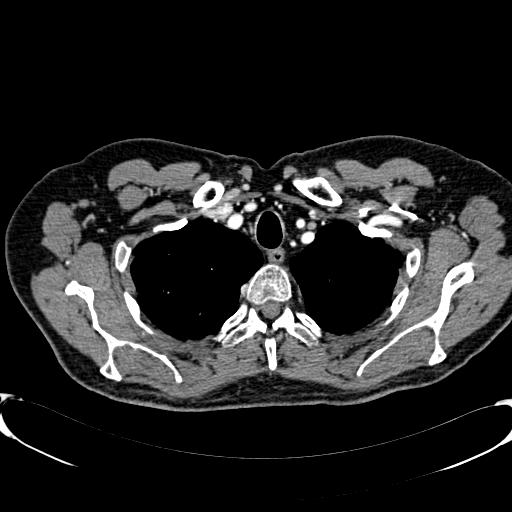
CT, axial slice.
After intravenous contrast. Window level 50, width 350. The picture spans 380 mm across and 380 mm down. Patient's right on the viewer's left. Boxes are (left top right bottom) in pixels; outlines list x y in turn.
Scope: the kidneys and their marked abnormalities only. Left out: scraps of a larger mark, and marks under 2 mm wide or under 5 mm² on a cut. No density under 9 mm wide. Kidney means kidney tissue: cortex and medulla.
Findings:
The slice lies above the level of the kidneys, by roughly 27 cm; no kidney tissue is cut.